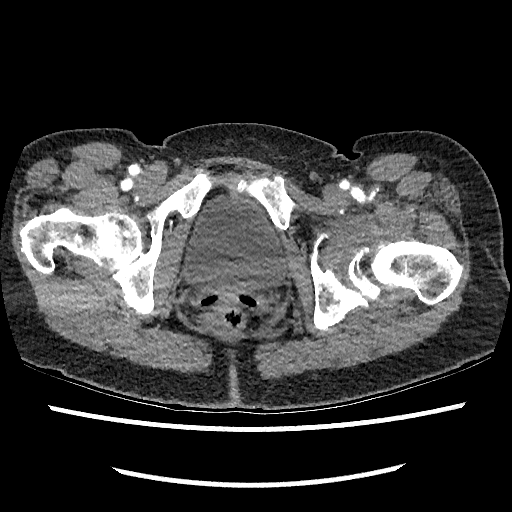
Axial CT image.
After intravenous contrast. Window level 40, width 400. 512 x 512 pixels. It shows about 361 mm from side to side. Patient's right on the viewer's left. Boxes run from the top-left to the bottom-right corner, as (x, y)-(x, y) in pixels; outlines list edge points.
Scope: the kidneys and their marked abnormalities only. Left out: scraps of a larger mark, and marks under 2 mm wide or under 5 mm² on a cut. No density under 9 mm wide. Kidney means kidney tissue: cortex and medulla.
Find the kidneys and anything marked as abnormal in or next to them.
This slice is about 15 cm below the level of the kidneys and shows no kidney.